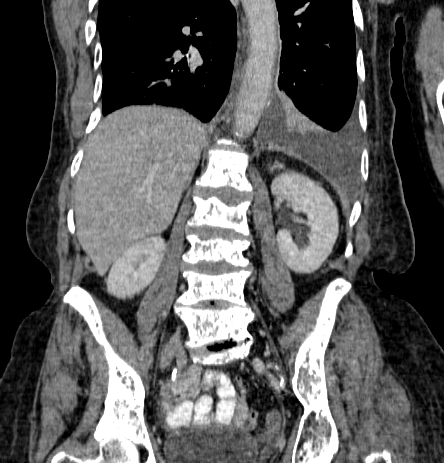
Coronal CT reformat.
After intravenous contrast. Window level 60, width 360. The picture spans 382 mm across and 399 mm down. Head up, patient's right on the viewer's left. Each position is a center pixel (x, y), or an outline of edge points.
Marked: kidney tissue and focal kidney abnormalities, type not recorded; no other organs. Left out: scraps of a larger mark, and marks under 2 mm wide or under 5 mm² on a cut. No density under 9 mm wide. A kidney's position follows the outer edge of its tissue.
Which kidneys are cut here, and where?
Right kidney tissue: outline (151, 235) (162, 235) (166, 242) (166, 251) (159, 270) (151, 284) (140, 293) (136, 294) (131, 298) (116, 298) (112, 296) (109, 293) (106, 286) (108, 273) (112, 266) (126, 249) (136, 242) (139, 242). Left kidney tissue: outline (284, 172) (295, 172) (299, 176) (305, 176) (315, 183) (320, 183) (321, 187) (330, 195) (337, 211) (338, 237) (335, 245) (331, 253) (323, 262) (320, 268) (309, 275) (293, 272) (290, 270) (278, 249) (276, 235) (278, 230) (282, 228) (286, 228) (290, 232) (295, 244) (301, 252) (303, 250) (307, 242) (309, 241) (310, 240) (308, 235) (311, 232) (307, 216) (303, 213) (296, 214) (293, 211) (291, 203) (288, 200) (278, 198) (274, 195) (272, 191) (272, 182) (277, 176).
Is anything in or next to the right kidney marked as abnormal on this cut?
No. No focal abnormality is marked in the right kidney on this image.
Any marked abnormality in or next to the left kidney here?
No. No abnormality is recorded in the left kidney on this cut.